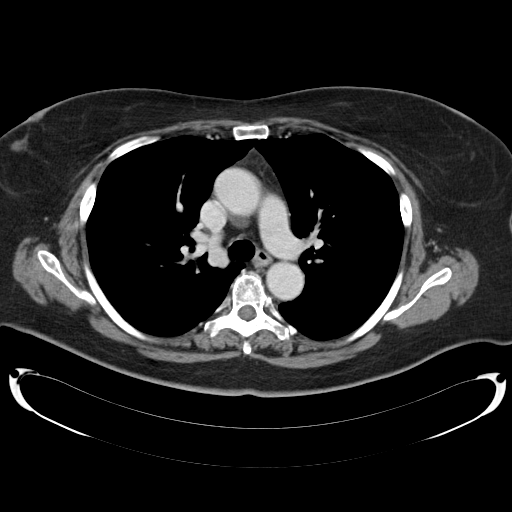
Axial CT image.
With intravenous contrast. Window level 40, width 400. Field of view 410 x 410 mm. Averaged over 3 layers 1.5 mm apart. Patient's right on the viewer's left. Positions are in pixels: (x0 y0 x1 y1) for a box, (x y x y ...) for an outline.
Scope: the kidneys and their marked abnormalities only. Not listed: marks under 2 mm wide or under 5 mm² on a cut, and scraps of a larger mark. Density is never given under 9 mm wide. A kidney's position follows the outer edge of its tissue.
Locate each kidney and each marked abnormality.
The slice lies above the level of the kidney, by roughly 22 cm; no kidney tissue is cut.